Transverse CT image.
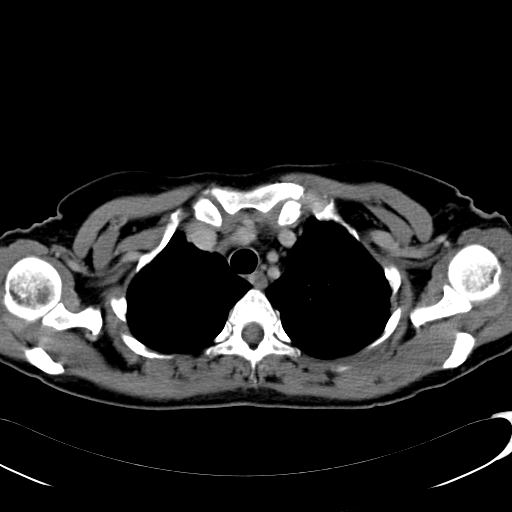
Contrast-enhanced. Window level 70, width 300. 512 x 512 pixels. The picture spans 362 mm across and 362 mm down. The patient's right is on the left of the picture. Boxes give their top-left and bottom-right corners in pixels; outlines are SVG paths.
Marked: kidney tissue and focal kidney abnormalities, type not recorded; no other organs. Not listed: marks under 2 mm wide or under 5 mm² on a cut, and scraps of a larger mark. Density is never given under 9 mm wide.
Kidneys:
The slice lies above the level of the kidneys, by roughly 19 cm; no kidney tissue is cut.